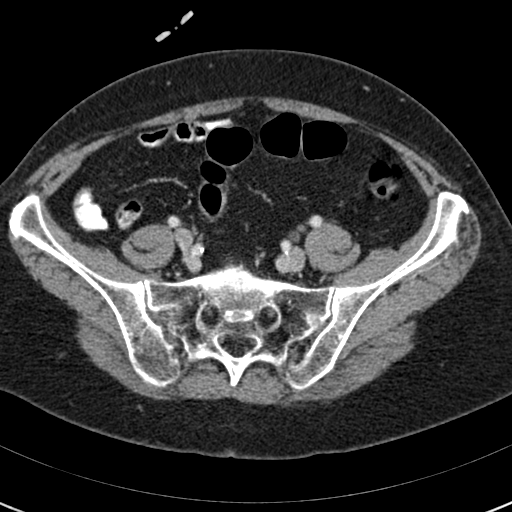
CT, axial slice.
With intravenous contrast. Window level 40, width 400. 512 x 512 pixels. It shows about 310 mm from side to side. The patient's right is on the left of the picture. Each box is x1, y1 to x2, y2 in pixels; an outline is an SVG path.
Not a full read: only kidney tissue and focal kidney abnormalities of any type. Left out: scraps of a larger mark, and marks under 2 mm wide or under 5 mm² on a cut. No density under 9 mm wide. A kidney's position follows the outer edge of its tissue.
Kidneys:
The slice lies below the level of the kidneys, by roughly 11 cm; no kidney tissue is cut.